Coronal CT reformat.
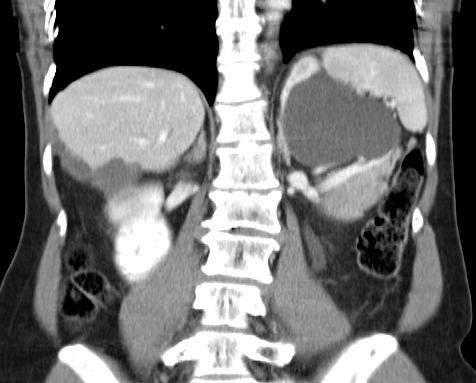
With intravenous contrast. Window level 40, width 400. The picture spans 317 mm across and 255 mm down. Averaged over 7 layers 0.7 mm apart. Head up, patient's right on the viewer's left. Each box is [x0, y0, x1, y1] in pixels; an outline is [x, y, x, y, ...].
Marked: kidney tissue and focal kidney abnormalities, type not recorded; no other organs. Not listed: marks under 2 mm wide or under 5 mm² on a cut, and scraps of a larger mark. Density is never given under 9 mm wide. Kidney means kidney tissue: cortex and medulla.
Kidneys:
Right kidney [108, 184, 164, 225]. The left kidney is not seen on this cut.
The right kidney shows no marked lesion here.